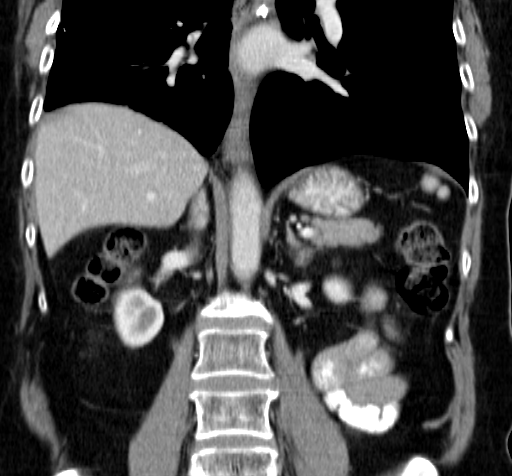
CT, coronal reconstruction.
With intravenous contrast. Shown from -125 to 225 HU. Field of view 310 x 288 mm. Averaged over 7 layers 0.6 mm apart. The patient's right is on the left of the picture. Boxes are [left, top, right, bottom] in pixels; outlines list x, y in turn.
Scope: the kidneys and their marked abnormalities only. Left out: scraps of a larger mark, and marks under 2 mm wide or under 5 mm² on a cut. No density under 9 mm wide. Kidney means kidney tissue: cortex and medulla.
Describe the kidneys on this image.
Right kidney tissue: outline [127, 289, 145, 290, 162, 306, 163, 325, 159, 332, 152, 339, 143, 345, 126, 344, 119, 330, 119, 321, 116, 313, 116, 302, 119, 296]. Left kidney tissue: outline [334, 279, 335, 280, 341, 280, 348, 288, 349, 295, 346, 299, 342, 301, 336, 301, 328, 296, 325, 289, 325, 283, 327, 281].
No abnormality is recorded in either kidney on this cut.